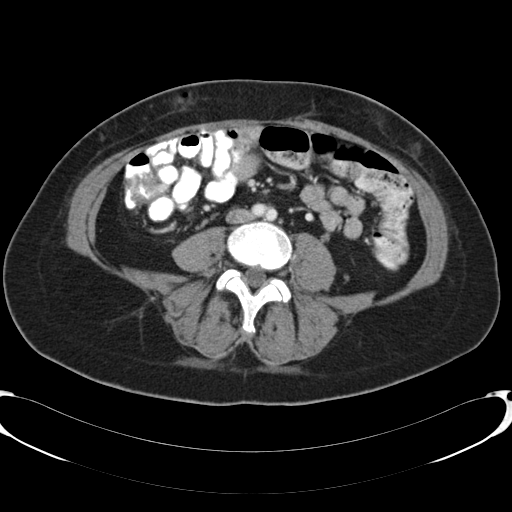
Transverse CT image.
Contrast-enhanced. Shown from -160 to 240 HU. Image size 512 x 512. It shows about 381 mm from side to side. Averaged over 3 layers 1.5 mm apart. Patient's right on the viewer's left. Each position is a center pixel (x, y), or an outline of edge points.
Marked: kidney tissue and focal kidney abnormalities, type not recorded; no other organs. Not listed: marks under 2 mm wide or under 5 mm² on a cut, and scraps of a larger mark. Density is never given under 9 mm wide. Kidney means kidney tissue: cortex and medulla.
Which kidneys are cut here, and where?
The slice lies below the level of the kidneys, by less than 3 cm; no kidney tissue is cut.
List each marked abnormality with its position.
None.